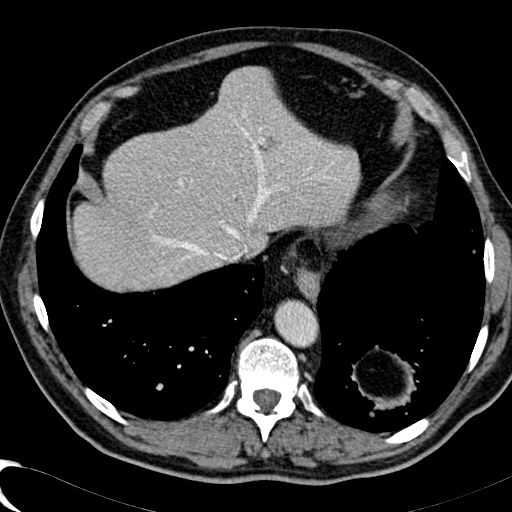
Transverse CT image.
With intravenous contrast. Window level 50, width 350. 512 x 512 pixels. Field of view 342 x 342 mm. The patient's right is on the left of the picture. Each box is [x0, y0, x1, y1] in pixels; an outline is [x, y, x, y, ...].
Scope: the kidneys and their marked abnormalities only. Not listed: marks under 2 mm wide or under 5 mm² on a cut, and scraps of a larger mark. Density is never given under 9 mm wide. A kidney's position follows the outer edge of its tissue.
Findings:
This slice is about 6 cm above the level of the kidneys and shows no kidney.